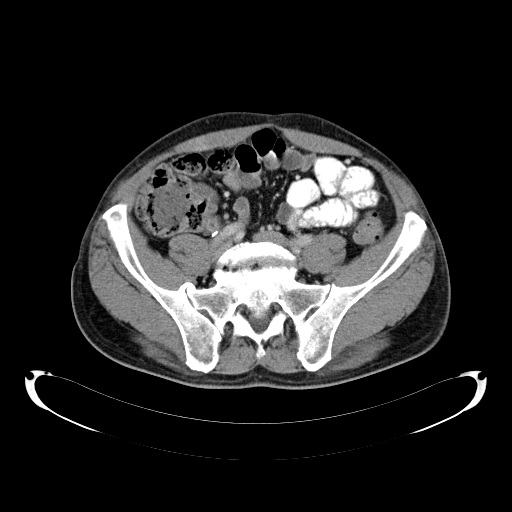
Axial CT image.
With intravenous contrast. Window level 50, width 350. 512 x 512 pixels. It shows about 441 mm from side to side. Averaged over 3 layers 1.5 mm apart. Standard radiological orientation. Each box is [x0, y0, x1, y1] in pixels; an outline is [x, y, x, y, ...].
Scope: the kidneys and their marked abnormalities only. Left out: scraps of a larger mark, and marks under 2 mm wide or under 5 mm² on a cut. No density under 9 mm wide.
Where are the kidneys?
This slice is about 6 cm below the level of the kidneys and shows no kidney.
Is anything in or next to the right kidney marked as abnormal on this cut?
No.
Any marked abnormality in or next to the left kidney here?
No.